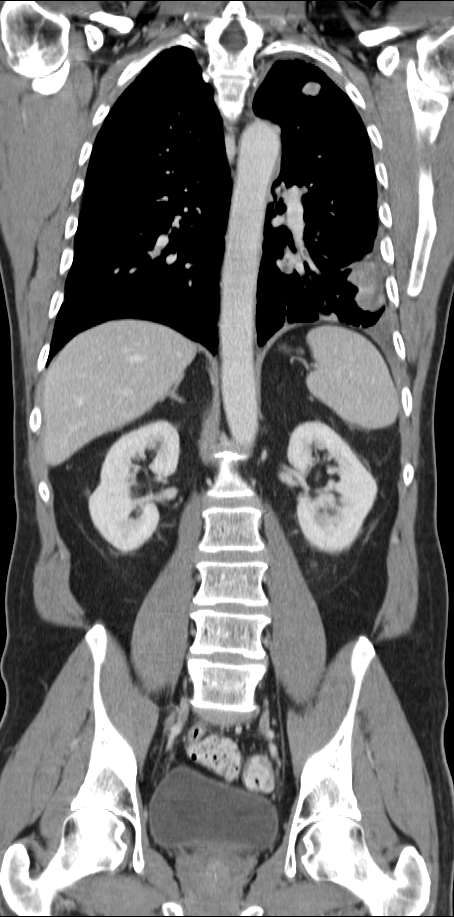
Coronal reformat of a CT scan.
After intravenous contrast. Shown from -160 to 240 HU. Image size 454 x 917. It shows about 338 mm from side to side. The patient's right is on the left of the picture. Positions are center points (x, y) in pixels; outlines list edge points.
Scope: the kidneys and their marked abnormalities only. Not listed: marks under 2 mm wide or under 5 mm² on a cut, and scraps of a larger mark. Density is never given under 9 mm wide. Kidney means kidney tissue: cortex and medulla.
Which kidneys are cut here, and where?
Right kidney tissue: outline (158, 421) (168, 422) (175, 428) (178, 433) (178, 465) (176, 467) (176, 471) (171, 475) (157, 476) (152, 472) (150, 466) (156, 457) (156, 452) (154, 450) (148, 450) (145, 453) (143, 459) (135, 459) (133, 461) (130, 468) (129, 476) (131, 497) (137, 510) (140, 504) (155, 504) (159, 510) (159, 520) (154, 532) (142, 546) (133, 552) (122, 552) (106, 540) (97, 527) (96, 523) (92, 519) (89, 508) (90, 497) (101, 481) (102, 467) (112, 447) (125, 435) (146, 425). Left kidney tissue: outline (309, 421) (320, 421) (335, 431) (347, 443) (360, 461) (372, 474) (377, 483) (377, 495) (371, 511) (362, 524) (354, 541) (349, 546) (341, 550) (322, 550) (312, 544) (304, 534) (300, 526) (296, 512) (300, 494) (307, 494) (314, 499) (317, 498) (332, 487) (328, 484) (330, 484) (340, 476) (339, 467) (333, 461) (329, 454) (325, 450) (316, 449) (314, 446) (312, 446) (310, 449) (314, 465) (309, 474) (306, 476) (299, 476) (296, 474) (288, 457) (289, 444) (294, 428).
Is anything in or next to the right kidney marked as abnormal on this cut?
No. No focal abnormality is marked in the right kidney on this image.
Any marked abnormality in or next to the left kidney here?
No. No focal abnormality is marked in the left kidney on this image.